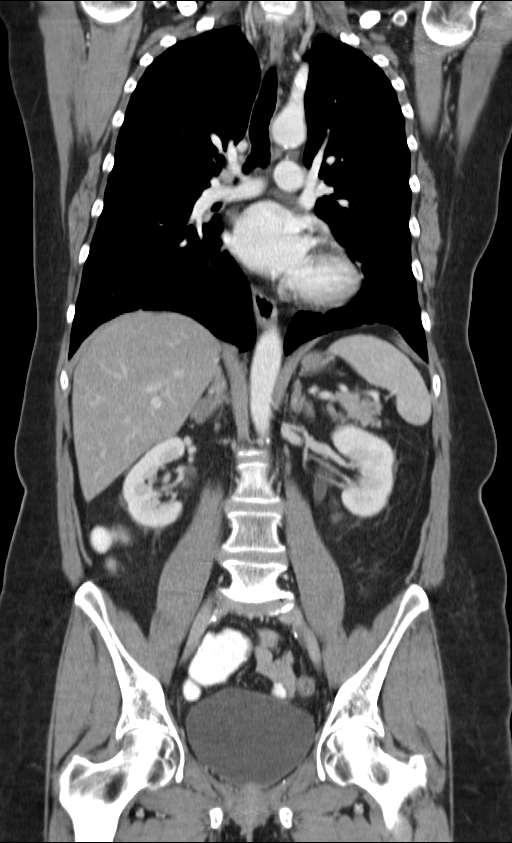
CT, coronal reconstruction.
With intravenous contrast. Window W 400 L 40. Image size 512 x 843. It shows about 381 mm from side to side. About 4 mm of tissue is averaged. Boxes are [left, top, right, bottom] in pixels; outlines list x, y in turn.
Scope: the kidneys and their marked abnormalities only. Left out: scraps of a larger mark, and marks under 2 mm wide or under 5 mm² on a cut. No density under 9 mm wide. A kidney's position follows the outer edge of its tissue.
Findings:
Right kidney tissue: outline [171, 437, 178, 437, 181, 439, 184, 444, 183, 453, 173, 461, 166, 464, 157, 472, 154, 483, 154, 489, 156, 491, 158, 501, 161, 504, 168, 502, 172, 498, 175, 498, 178, 502, 180, 502, 182, 510, 178, 514, 177, 519, 171, 524, 161, 529, 152, 529, 142, 524, 139, 524, 130, 512, 128, 501, 123, 494, 123, 484, 130, 470, 154, 446]. Left kidney tissue: outline [343, 426, 352, 426, 375, 435, 382, 439, 391, 448, 392, 451, 391, 492, 382, 510, 372, 517, 360, 517, 352, 514, 344, 505, 342, 499, 343, 491, 350, 484, 356, 482, 358, 474, 358, 469, 337, 449, 335, 442, 333, 440, 333, 434, 335, 431].
The left kidney shows no marked abnormality here.